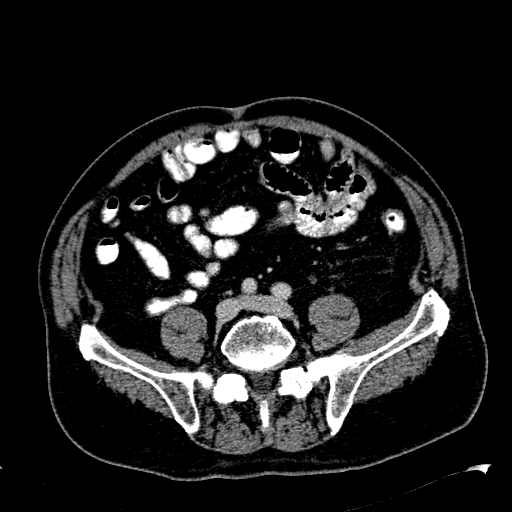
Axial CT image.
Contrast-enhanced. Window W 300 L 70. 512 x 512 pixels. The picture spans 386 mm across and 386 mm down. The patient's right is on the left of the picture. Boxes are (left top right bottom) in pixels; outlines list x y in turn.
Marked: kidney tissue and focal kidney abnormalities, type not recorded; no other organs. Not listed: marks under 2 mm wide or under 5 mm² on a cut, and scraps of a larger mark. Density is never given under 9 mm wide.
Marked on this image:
No kidney is on this slice, which lies less than 3 cm below the level of the kidney.